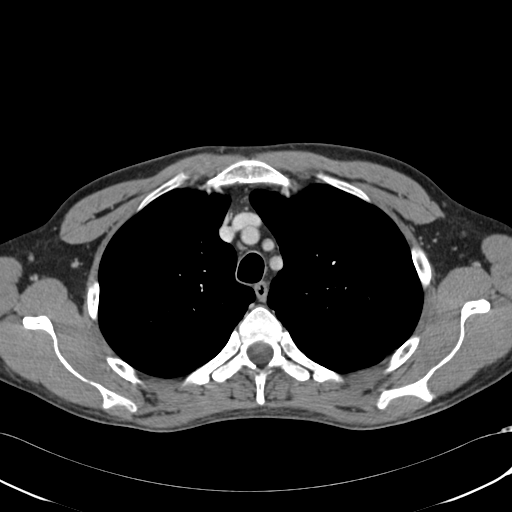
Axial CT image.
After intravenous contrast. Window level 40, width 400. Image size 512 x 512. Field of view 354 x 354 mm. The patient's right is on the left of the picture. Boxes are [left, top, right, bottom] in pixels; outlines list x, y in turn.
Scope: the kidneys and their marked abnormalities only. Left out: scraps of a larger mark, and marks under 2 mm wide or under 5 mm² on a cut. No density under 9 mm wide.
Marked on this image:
This slice is about 24 cm above the level of the kidneys and shows no kidney.